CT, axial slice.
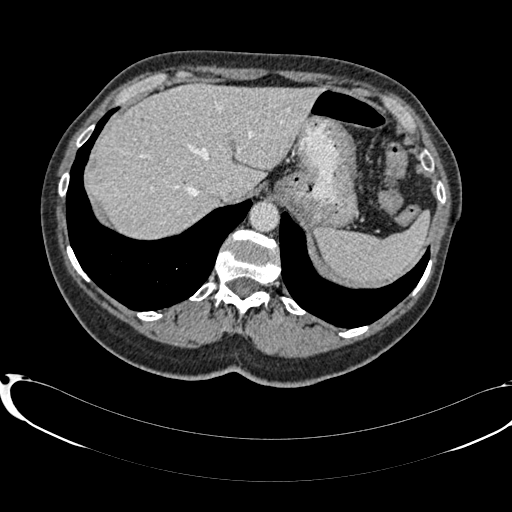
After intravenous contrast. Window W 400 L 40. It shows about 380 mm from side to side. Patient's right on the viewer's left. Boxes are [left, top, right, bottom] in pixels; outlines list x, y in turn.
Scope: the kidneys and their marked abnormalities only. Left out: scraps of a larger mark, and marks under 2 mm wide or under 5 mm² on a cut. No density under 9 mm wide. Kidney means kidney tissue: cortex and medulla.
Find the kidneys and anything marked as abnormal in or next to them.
No kidney is on this slice, which lies roughly 3 cm above the level of the kidneys.